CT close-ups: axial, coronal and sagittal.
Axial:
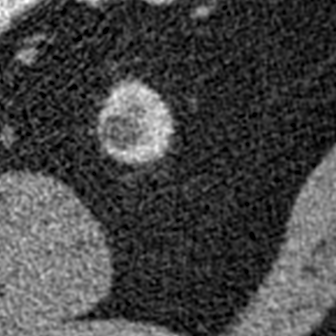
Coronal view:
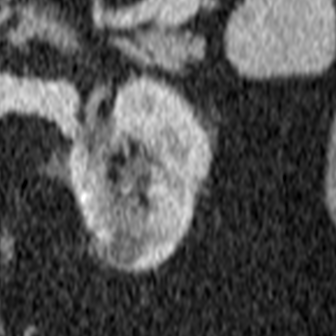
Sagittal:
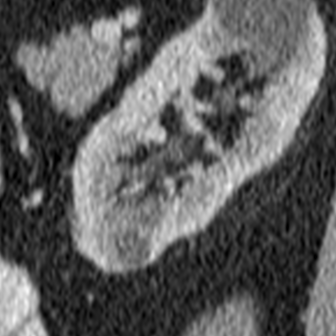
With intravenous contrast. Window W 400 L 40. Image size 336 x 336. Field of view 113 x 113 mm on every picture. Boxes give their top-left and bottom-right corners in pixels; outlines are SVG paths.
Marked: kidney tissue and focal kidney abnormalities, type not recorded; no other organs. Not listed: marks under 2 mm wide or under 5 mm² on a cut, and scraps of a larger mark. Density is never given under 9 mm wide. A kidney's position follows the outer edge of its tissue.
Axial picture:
Left kidney tissue: outline M126 80L140 82L146 85L148 89L160 94V98L167 106V110L172 113V122L174 124L172 130V146L168 148L167 154L162 159H157L156 162L150 166H134L129 163H121L118 157L112 156L109 152V148H112L124 152L139 141L142 136V128L138 120L143 119L146 116V109L143 106L135 103L128 109V111L133 114L132 117L109 115L105 123L103 125L100 124V113L105 103V97Z; the slice crosses its lower third.
- The left kidney has a focal lesion of 1.8 x 1.4 cm, at x1=100 y1=101 x2=148 y2=154; about 10 HU inside, close to water in density, hypodense to the adjacent parenchyma (120 HU).
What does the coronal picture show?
Left kidney tissue: outline M135 80L162 82L178 92L193 109L202 123L209 141L206 170L197 196L193 221L188 228V232L169 259L165 260L159 268L152 269L146 273H135L132 271L145 247L144 240L142 238L134 237L129 233H115L107 240L103 248L99 249L89 232L88 225L82 218L71 187L70 174V159L73 155L72 149L75 145L83 153L91 157H108L111 155L114 156V160L111 167V186L136 210L143 211L146 208V175L142 164L131 154H114L115 146L110 142L113 133L110 124L112 120L111 110L114 101L125 83Z.
Focal lesion of the left kidney, medial part, 1.4 x 1.3 cm, at x1=74 y1=119 x2=118 y2=159.
1.5 x 1.3 cm focal lesion of the left kidney, lower third, at x1=101 y1=231 x2=147 y2=270.
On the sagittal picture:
Left kidney tissue: outline M207 4L211 6L212 15L217 28L226 36L239 42L243 53L234 55L215 65L196 82L188 93L180 94L167 103L159 115L158 120L143 135L127 163L122 186L130 197L135 200H150L168 187H180L204 162L210 161L216 155L217 150L223 148L228 140L236 139L238 137L237 132L241 128L247 113L251 110L256 101L262 97L264 90L272 79L271 70L268 65L275 60L282 58L289 51L305 42L311 36L314 30V8L319 11L326 34V62L318 89L286 147L272 162L242 185L222 207L218 215L200 233L185 241L172 244L156 260L151 257L154 247L150 238L139 237L135 233H130L125 237L113 238L111 241L117 257L126 271L122 274L105 273L100 269L95 268L92 263L83 256L76 248L73 238V175L81 151L92 128L118 106L129 87L147 71L158 55L181 29L191 26Z.
1.6 x 1.3 cm focal lesion of the left kidney, lower third, at x1=108 y1=231 x2=156 y2=271.
The left kidney has a focal lesion of 0.8 x 0.5 cm, lower third, at x1=137 y1=208 x2=164 y2=230.
Left renal focal lesion, at x1=208 y1=0 x2=316 y2=70; partly outside the picture.
Axial x1=100 y1=101 x2=148 y2=154, coronal x1=101 y1=231 x2=147 y2=270 and sagittal x1=108 y1=231 x2=156 y2=271 show the same focal lesion: left kidney, lower third, transverse 15 mm, AP 17 mm, craniocaudal 12 mm.